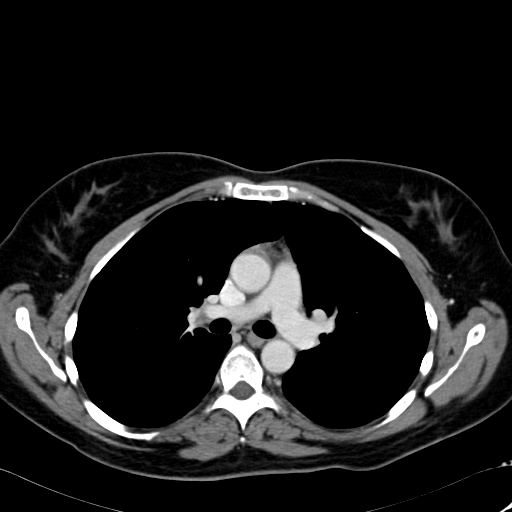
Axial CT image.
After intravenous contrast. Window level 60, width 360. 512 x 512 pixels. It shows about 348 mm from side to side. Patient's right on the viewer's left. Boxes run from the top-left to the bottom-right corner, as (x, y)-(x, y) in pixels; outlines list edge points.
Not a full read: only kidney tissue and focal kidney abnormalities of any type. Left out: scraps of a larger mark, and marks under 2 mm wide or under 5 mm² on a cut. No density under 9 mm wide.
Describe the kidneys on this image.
No kidney is on this slice, which lies roughly 15 cm above the level of the kidneys.